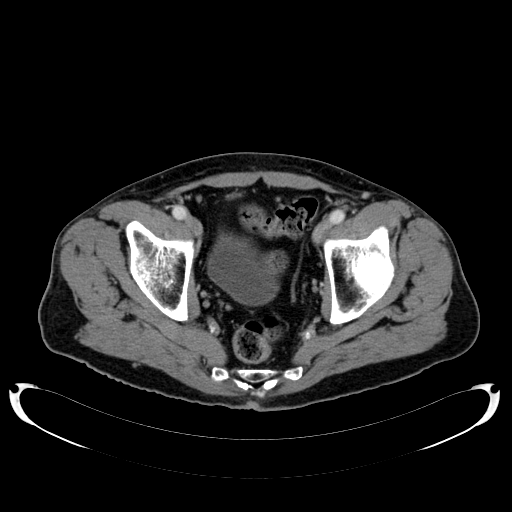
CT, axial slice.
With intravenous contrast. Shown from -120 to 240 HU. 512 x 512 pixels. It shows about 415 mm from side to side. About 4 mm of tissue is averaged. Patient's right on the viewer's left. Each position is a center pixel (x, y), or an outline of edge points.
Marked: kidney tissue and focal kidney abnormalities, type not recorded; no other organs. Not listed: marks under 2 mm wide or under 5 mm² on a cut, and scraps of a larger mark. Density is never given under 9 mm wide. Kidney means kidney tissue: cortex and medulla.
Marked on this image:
The slice lies below the level of the kidneys, by about 15 cm; no kidney tissue is cut.